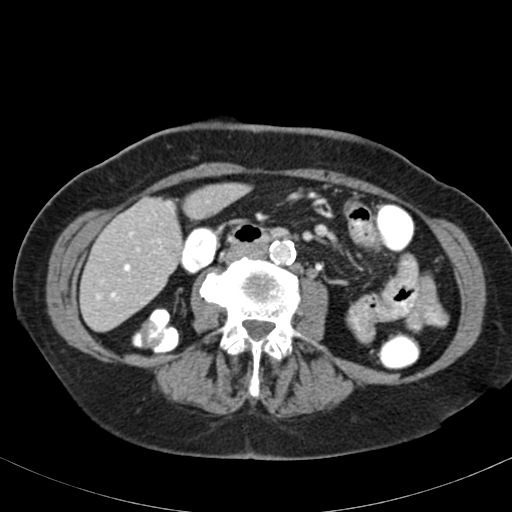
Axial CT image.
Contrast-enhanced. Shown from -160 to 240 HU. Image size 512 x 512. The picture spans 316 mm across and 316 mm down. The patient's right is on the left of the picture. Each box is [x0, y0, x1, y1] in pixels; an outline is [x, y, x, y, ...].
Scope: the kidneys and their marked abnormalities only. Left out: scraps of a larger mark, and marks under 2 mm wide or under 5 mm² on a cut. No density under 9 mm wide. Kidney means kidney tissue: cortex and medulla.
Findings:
No kidney is on this slice, which lies less than 3 cm below the level of the kidneys.